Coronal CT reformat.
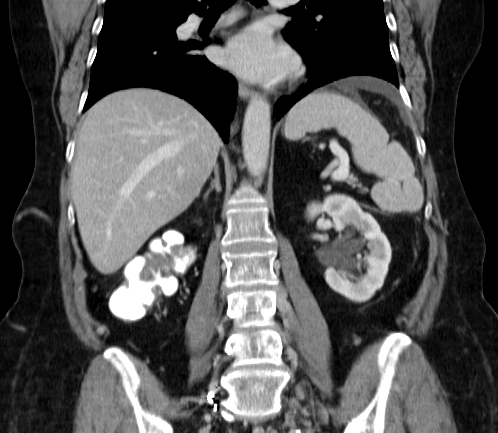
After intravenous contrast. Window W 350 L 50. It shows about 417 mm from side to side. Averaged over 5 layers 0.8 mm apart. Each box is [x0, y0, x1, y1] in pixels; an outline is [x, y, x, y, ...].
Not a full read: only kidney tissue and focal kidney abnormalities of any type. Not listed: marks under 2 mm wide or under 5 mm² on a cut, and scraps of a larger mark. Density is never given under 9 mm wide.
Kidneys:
The right renal fossa holds no kidney. Left kidney tissue: outline [331, 194, 345, 194, 355, 199, 364, 211, 367, 211, 375, 218, 380, 225, 381, 230, 385, 233, 388, 241, 391, 244, 392, 259, 388, 268, 385, 282, 380, 290, 378, 290, 373, 297, 364, 303, 356, 303, 350, 301, 342, 295, 338, 294, 332, 290, 325, 279, 325, 271, 327, 267, 332, 266, 340, 272, 343, 272, 347, 277, 354, 282, 361, 279, 367, 271, 367, 256, 369, 253, 367, 241, 364, 240, 362, 235, 353, 227, 349, 226, 342, 230, 336, 230, 331, 217, 326, 213, 312, 220, 308, 219, 308, 206, 311, 203, 321, 203, 326, 197].
| Finding | Site and notes | Size | Density | Location |
|---|---|---|---|---|
| area marked in the renal sinus, left kidney | like every area marked in the sinus, possibly part of the collecting system rather than a lesion | - | average density 10 HU, close to water in density, darker than the nearby kidney tissue (about 95 HU) | outline [335, 238, 348, 238, 350, 240, 356, 240, 359, 244, 359, 247, 356, 248, 363, 252, 354, 253, 349, 256, 352, 258, 361, 260, 359, 264, 356, 264, 353, 266, 354, 270, 351, 272, 342, 272, 344, 270, 339, 267, 334, 267, 327, 263, 323, 263, 320, 260, 318, 254, 316, 252, 313, 252, 320, 250, 322, 247, 329, 244, 325, 242, 332, 241] |
| area marked in the renal sinus, left kidney | - | - | - | [339, 228, 357, 237] |